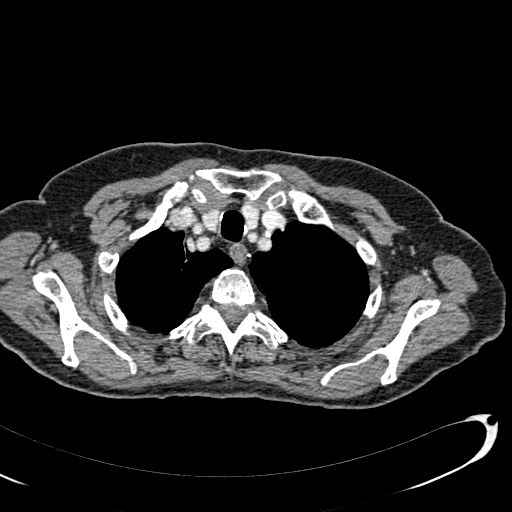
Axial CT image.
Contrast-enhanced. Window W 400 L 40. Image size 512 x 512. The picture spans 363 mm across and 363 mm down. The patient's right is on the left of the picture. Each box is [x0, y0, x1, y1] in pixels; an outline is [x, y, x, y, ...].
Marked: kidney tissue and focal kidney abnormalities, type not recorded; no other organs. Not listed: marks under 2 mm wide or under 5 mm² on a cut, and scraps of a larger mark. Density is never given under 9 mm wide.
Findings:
No kidney is on this slice, which lies roughly 24 cm above the level of the kidneys.